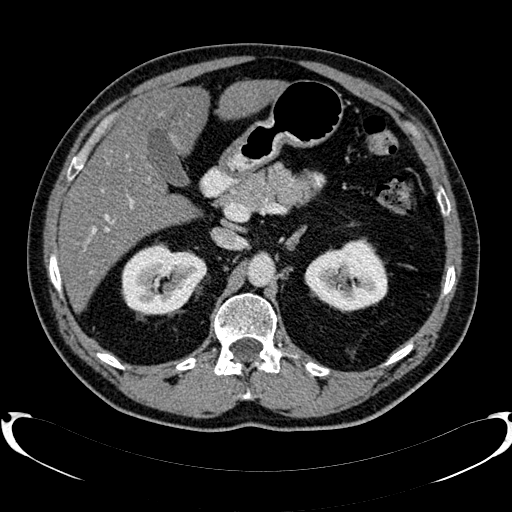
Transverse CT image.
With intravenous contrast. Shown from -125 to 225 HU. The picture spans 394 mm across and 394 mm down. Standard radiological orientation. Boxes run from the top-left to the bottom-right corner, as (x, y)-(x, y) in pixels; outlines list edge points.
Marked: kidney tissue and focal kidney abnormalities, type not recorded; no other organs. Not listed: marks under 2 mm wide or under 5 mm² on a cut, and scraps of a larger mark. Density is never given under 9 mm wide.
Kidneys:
Right kidney tissue: (119, 242)-(209, 316), cut through its upper third. The left renal parenchyma is at (304, 238)-(390, 312), cut through its upper third.
No focal abnormality is marked in either kidney on this image.